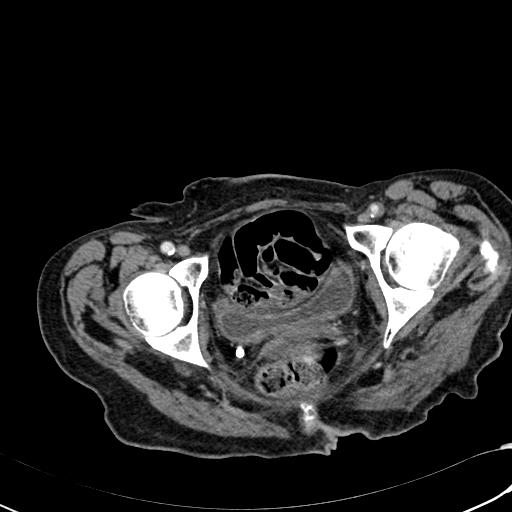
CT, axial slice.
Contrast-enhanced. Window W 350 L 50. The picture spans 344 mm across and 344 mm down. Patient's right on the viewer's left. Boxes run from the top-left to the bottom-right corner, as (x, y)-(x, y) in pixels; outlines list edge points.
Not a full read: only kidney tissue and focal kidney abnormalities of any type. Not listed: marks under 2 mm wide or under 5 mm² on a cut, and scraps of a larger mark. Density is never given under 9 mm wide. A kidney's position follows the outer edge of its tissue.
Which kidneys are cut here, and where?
The slice lies below the level of the kidneys, by about 16 cm; no kidney tissue is cut.
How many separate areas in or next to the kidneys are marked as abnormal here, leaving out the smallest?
None.